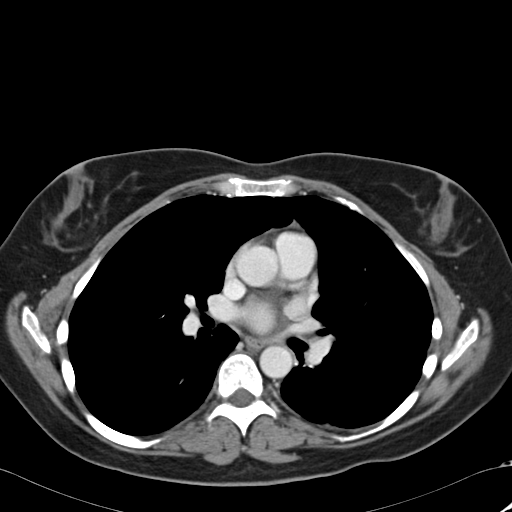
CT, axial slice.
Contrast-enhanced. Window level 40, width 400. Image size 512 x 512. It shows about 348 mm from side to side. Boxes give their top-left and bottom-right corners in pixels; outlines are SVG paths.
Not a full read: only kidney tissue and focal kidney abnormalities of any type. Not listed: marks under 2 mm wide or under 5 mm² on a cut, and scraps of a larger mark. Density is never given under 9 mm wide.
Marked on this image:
The slice lies above the level of the kidneys, by roughly 13 cm; no kidney tissue is cut.